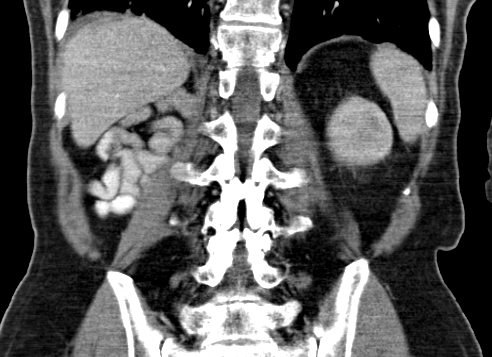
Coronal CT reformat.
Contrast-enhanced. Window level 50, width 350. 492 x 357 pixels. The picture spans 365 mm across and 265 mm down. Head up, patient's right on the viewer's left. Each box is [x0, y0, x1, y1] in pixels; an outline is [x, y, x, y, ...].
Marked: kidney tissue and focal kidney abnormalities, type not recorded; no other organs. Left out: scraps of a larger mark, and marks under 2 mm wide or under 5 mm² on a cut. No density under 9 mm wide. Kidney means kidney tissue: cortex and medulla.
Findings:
No right kidney on this image. Left kidney [326, 95, 395, 166].
No focal abnormality is marked in the left kidney on this image.